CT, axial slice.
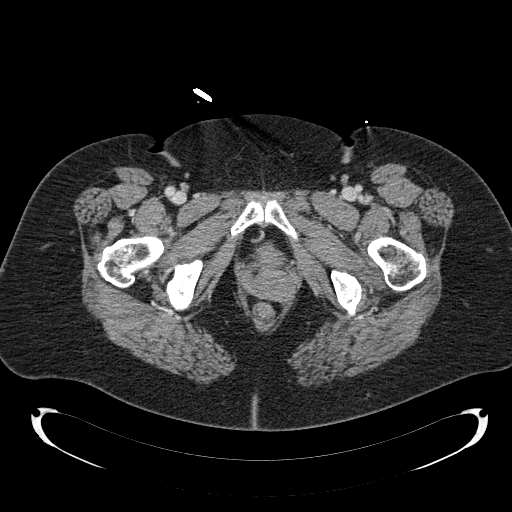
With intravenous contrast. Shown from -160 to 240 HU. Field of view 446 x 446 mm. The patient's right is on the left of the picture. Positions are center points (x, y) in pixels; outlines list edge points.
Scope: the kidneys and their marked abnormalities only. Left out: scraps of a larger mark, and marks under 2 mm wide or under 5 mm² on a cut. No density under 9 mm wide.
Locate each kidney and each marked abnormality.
No kidney is on this slice, which lies about 18 cm below the level of the kidneys.